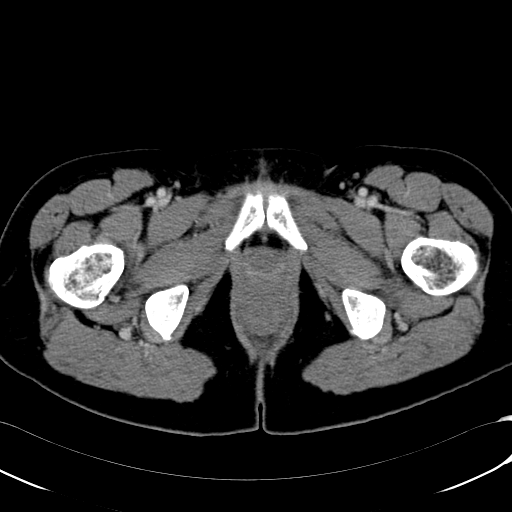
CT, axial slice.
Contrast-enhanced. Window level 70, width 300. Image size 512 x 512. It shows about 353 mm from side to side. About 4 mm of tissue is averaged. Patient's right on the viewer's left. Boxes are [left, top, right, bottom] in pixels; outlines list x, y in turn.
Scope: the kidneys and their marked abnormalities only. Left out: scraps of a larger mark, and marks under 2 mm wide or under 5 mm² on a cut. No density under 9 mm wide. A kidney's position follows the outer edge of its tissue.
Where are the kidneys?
No kidney is on this slice, which lies about 21 cm below the level of the kidneys.
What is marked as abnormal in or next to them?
None.